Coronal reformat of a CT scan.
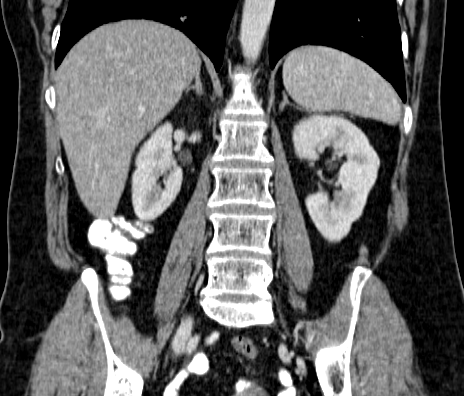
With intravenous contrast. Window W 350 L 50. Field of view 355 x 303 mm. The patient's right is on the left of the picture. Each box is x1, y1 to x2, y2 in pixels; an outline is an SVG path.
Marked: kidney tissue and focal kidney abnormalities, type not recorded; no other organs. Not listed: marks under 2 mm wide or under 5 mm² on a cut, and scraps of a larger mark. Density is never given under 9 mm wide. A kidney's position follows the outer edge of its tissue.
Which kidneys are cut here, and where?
The right renal parenchyma is at x1=130 y1=122 x2=185 y2=225. The left renal parenchyma is at x1=291 y1=114 x2=382 y2=245.
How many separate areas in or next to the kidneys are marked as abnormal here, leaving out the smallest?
None.
No abnormality is recorded in either kidney on this cut.